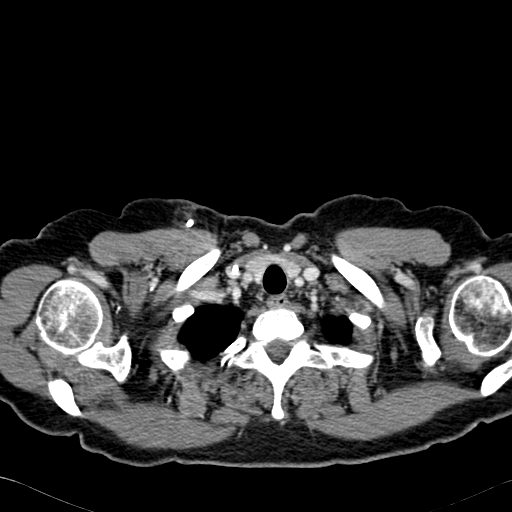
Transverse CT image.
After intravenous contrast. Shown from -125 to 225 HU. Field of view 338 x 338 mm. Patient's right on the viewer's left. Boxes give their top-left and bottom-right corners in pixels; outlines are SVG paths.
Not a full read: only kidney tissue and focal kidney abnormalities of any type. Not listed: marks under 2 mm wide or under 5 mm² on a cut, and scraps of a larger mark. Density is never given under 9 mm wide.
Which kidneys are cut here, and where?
The slice lies above the level of the kidneys, by about 22 cm; no kidney tissue is cut.
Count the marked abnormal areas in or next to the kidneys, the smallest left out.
None.